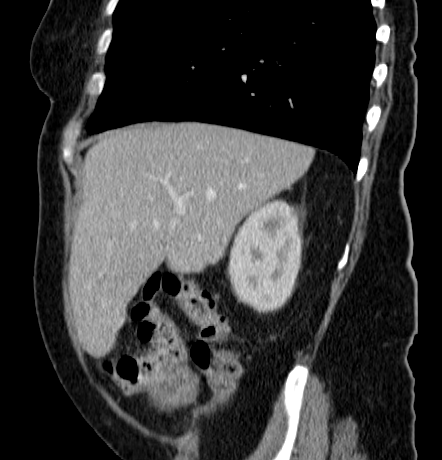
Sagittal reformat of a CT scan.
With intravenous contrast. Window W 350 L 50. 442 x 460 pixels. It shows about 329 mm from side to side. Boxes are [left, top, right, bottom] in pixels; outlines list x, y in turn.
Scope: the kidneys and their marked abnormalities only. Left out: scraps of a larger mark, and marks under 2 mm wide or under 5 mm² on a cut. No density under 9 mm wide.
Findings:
Right kidney tissue: outline [273, 201, 285, 202, 293, 211, 292, 214, 298, 219, 299, 235, 302, 243, 302, 251, 295, 284, 291, 294, 287, 298, 285, 303, 280, 308, 271, 312, 259, 312, 249, 305, 240, 301, 237, 297, 233, 290, 231, 278, 229, 275, 229, 263, 232, 247, 244, 222, 253, 212].
Right renal focal lesion, at [291, 208, 303, 220]; seen only at its margin on this cut.